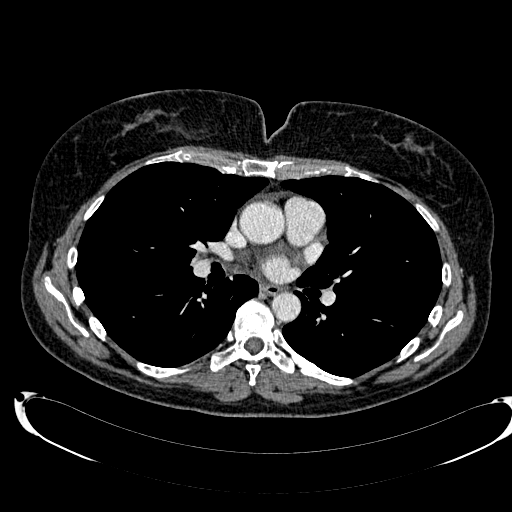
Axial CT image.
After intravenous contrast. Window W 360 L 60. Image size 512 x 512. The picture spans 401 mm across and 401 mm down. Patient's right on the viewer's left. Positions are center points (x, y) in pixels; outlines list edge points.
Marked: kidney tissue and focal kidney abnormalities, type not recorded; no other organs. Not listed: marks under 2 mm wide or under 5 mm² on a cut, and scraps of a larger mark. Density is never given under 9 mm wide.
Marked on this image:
The slice lies above the level of the kidneys, by roughly 14 cm; no kidney tissue is cut.